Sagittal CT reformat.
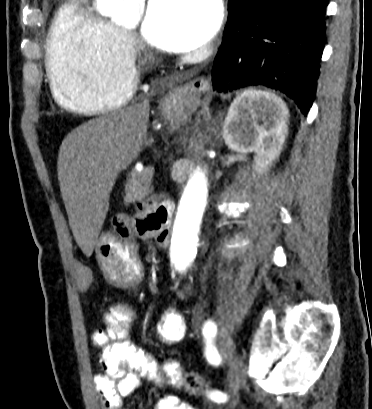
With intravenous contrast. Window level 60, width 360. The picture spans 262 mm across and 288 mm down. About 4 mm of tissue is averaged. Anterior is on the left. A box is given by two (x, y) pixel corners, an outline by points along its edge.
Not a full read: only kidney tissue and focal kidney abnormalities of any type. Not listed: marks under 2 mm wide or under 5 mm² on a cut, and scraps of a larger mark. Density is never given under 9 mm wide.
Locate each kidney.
Left kidney (222, 87)-(289, 174).
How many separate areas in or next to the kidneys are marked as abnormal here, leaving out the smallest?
None.
No focal abnormality is recorded in the left kidney on this cut.